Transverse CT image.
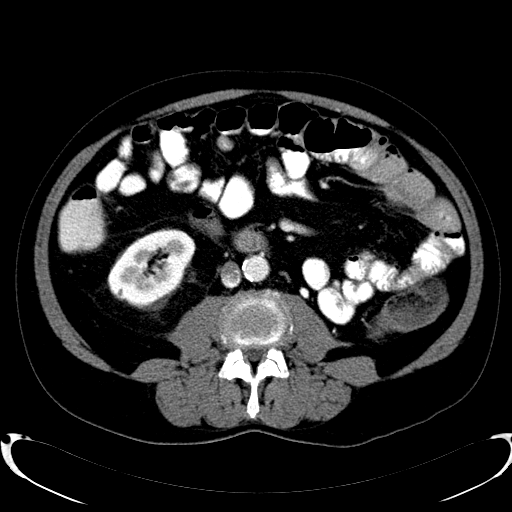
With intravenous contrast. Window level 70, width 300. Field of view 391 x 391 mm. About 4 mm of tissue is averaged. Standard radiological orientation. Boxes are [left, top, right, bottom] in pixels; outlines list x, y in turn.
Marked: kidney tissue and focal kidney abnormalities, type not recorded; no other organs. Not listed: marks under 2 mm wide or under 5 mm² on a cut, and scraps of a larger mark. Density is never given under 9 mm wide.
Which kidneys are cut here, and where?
Right kidney tissue: [107, 228, 197, 310]; the slice crosses its lower third. There is no left kidney.
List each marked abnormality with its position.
0.6 x 0.3 cm lesion of the right kidney, posterolateral part, at [116, 287, 123, 298].